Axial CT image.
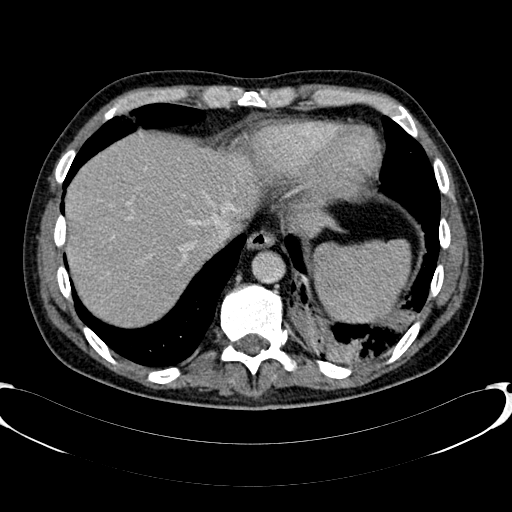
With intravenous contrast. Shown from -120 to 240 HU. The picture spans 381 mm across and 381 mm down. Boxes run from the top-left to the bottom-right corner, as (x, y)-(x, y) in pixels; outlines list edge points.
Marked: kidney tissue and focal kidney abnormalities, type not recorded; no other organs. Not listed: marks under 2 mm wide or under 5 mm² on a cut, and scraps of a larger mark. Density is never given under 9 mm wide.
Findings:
The slice lies above the level of the kidneys, by about 4 cm; no kidney tissue is cut.